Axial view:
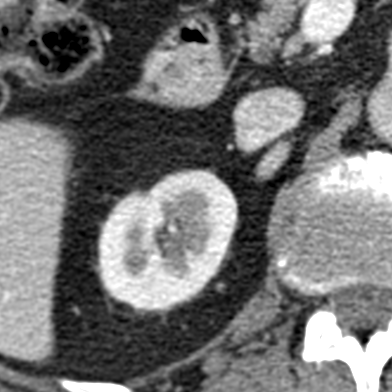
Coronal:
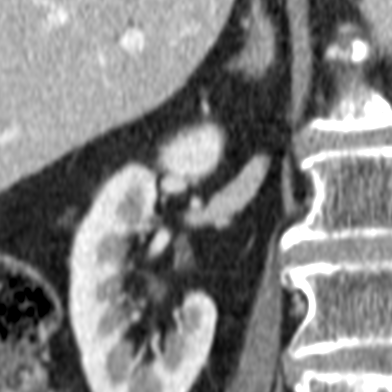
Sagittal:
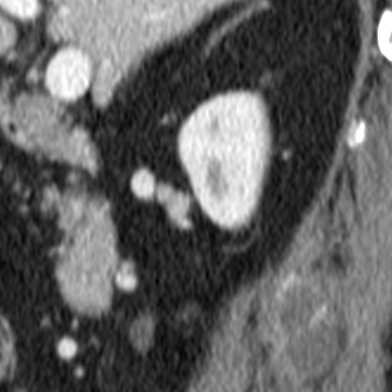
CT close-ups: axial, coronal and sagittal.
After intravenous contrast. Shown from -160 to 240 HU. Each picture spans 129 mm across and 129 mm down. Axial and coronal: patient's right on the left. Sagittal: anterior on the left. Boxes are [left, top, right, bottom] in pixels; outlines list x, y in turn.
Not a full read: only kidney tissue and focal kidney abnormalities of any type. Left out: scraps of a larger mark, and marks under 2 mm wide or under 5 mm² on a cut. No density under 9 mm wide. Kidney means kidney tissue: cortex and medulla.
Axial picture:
Right kidney tissue: outline [179, 170, 212, 170, 217, 173, 232, 190, 237, 198, 237, 223, 234, 227, 232, 238, 215, 274, 194, 300, 176, 305, 167, 310, 140, 310, 138, 308, 133, 308, 126, 303, 117, 301, 104, 288, 99, 278, 97, 272, 99, 233, 106, 221, 106, 216, 124, 196, 133, 189, 140, 192, 150, 189, 161, 180]; the slice crosses its upper pole.
The right kidney shows no marked lesion here.
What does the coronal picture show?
Right kidney tissue: in two parts, outline [133, 162, 147, 167, 153, 172, 156, 184, 156, 204, 150, 218, 138, 228, 126, 254, 121, 277, 124, 297, 121, 304, 120, 318, 132, 354, 139, 361, 147, 364, 153, 354, 166, 340, 174, 322, 180, 315, 173, 308, 177, 307, 189, 294, 205, 293, 209, 296, 216, 308, 215, 329, 208, 356, 199, 374, 186, 391, 93, 391, 72, 329, 69, 271, 71, 266, 71, 252, 79, 226, 89, 213, 96, 193, 118, 171] and outline [194, 128, 209, 128, 218, 131, 225, 144, 220, 162, 200, 178, 188, 174, 168, 174, 163, 172, 159, 161, 168, 143] (cut off by the picture's edge).
No focal abnormality is marked in the right kidney on this image.
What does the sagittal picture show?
Right kidney tissue: outline [233, 91, 248, 91, 259, 97, 261, 107, 267, 115, 270, 126, 265, 139, 267, 163, 264, 167, 263, 182, 258, 190, 258, 204, 255, 213, 236, 233, 221, 228, 203, 213, 192, 193, 187, 173, 176, 155, 177, 142, 182, 127, 201, 103, 211, 97].
No lesion is recorded in the right kidney on this cut.